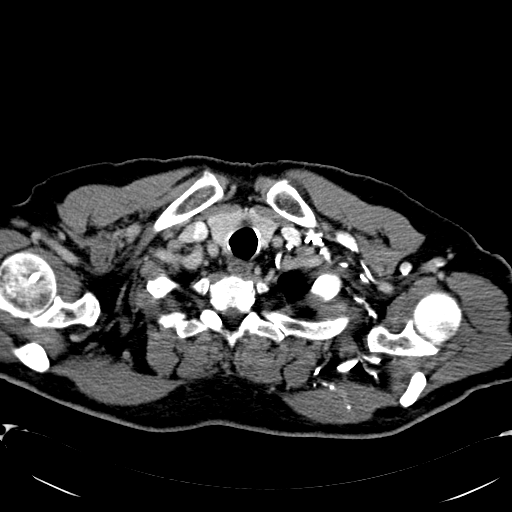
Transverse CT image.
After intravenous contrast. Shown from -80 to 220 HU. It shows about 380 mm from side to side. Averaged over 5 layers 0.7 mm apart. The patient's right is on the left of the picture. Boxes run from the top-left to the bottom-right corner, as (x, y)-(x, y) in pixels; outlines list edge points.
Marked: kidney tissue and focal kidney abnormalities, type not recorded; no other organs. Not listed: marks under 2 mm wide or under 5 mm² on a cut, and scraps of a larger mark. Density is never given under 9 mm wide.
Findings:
This slice is about 28 cm above the level of the kidney and shows no kidney.